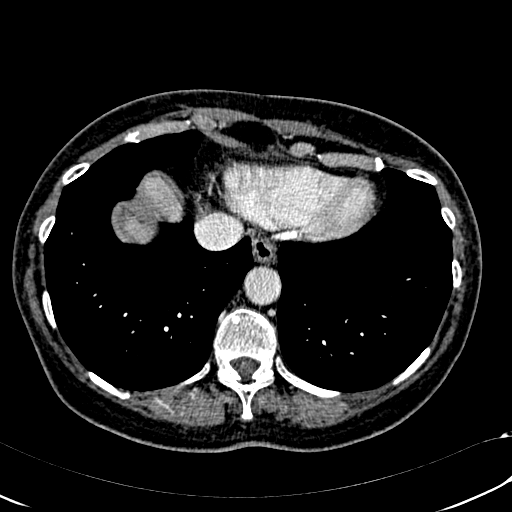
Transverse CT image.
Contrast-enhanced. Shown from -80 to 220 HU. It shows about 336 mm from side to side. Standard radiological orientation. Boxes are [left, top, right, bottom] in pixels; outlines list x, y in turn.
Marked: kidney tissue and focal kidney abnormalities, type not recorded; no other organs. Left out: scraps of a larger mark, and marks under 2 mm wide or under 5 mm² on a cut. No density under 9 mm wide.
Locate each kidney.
The slice lies above the level of the kidneys, by about 5 cm; no kidney tissue is cut.
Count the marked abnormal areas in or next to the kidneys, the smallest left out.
None.